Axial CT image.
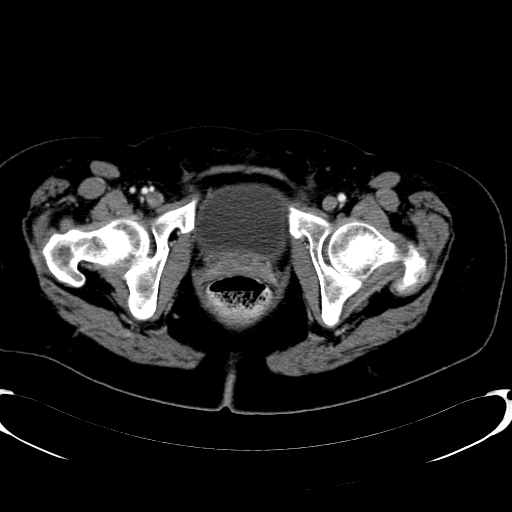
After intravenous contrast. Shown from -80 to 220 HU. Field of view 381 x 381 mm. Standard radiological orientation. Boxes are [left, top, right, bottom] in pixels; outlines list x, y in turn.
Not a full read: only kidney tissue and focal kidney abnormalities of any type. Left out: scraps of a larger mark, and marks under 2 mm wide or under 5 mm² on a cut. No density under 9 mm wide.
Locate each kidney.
This slice is roughly 17 cm below the level of the kidneys and shows no kidney.
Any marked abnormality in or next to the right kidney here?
No.
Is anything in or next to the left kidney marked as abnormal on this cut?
No.